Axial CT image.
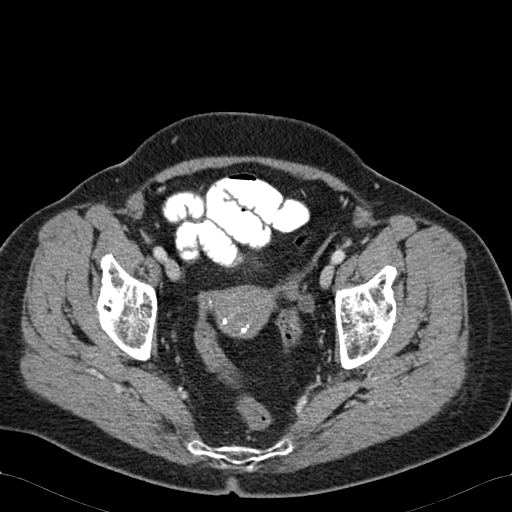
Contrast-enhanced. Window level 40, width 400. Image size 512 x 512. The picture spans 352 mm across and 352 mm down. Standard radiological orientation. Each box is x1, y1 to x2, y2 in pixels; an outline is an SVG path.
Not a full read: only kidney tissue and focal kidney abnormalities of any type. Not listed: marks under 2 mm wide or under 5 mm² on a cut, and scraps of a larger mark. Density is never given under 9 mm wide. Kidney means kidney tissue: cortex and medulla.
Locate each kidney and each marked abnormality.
The slice lies below the level of the kidney, by roughly 13 cm; no kidney tissue is cut.